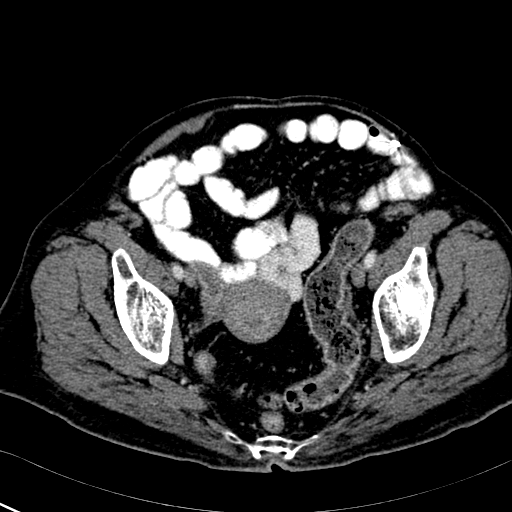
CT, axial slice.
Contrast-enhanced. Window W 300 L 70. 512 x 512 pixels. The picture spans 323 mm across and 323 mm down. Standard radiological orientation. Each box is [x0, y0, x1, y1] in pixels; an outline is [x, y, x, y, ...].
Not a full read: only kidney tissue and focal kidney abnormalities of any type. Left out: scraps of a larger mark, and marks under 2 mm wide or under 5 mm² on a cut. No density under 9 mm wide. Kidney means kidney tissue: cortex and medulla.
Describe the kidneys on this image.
This slice is about 13 cm below the level of the kidneys and shows no kidney.